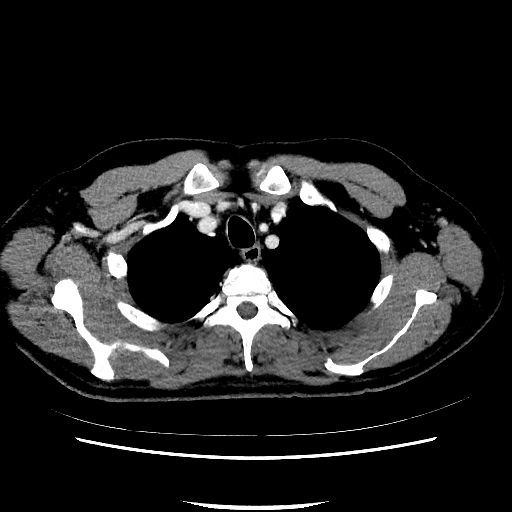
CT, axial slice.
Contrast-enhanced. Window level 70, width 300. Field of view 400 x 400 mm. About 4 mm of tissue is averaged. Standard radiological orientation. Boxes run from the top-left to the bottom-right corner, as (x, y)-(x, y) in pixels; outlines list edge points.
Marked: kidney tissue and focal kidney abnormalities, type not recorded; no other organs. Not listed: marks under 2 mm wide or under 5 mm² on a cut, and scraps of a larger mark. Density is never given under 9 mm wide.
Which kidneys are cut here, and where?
This slice is roughly 24 cm above the level of the kidneys and shows no kidney.
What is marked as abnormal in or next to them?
None.